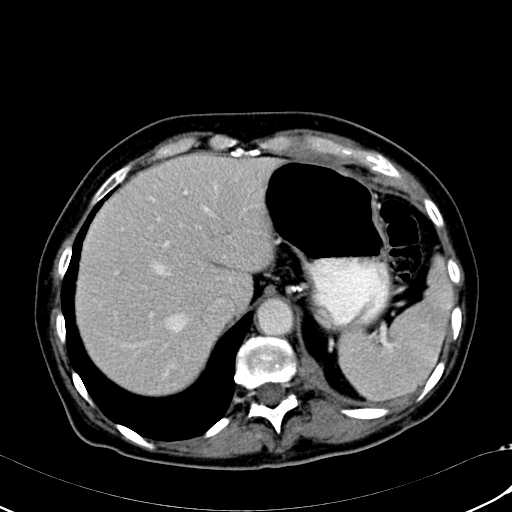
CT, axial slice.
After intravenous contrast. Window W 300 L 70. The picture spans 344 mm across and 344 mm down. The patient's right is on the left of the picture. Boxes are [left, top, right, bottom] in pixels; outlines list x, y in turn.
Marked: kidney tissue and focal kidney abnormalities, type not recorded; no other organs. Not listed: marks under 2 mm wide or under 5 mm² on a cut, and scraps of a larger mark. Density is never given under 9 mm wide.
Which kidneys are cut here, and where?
The slice lies above the level of the kidneys, by less than 3 cm; no kidney tissue is cut.
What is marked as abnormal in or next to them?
None.